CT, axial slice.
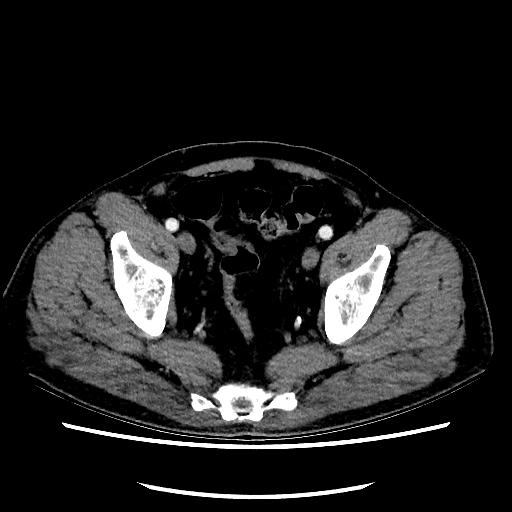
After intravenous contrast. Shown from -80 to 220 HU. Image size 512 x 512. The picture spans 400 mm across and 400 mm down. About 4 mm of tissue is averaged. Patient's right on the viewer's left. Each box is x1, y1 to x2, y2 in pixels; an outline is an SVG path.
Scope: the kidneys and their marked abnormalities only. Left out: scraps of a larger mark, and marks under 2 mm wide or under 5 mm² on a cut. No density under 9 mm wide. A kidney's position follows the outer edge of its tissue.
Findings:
No kidney is on this slice, which lies about 14 cm below the level of the kidneys.